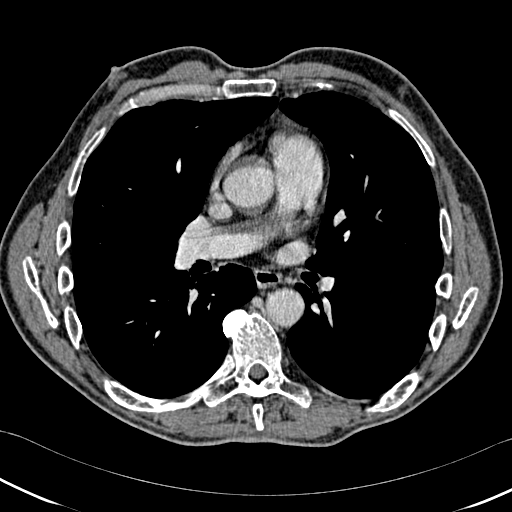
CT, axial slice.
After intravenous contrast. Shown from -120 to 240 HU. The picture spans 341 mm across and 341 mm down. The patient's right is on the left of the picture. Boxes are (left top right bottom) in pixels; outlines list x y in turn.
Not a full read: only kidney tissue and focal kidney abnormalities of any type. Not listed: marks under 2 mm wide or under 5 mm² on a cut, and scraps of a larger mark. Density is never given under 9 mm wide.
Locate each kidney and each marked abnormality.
The slice lies above the level of the kidneys, by roughly 12 cm; no kidney tissue is cut.